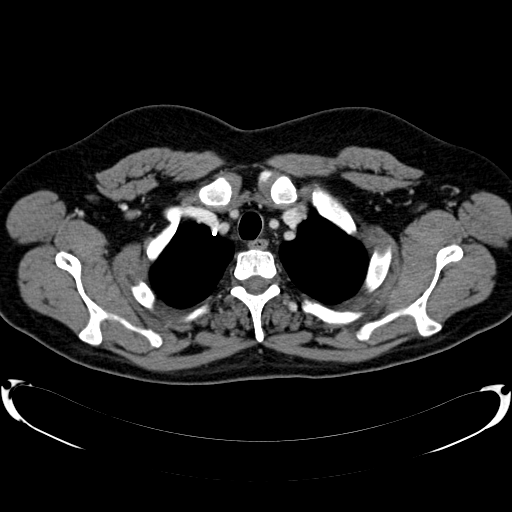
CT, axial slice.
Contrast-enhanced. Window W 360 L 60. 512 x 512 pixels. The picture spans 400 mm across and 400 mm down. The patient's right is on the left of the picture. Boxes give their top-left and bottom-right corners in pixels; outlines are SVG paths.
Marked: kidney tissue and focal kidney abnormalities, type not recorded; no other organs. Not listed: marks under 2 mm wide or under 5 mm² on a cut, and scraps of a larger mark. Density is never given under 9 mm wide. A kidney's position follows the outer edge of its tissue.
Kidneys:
The slice lies above the level of the kidneys, by about 25 cm; no kidney tissue is cut.